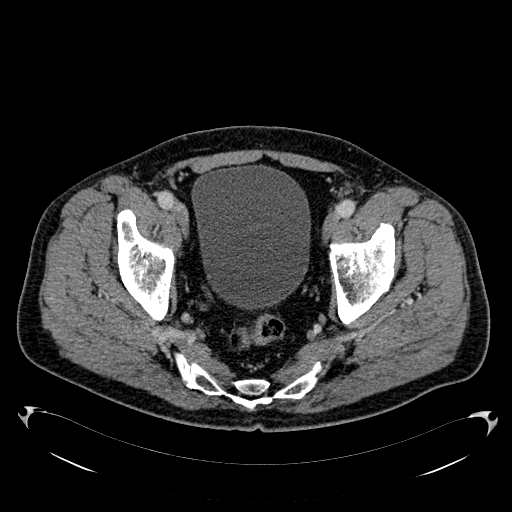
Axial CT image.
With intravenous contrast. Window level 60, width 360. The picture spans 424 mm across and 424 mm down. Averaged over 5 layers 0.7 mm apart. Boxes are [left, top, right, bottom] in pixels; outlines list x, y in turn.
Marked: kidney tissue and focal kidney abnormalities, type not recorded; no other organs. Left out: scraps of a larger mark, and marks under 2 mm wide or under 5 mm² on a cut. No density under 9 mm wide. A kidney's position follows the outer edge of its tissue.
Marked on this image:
No kidney is on this slice, which lies roughly 14 cm below the level of the kidney.